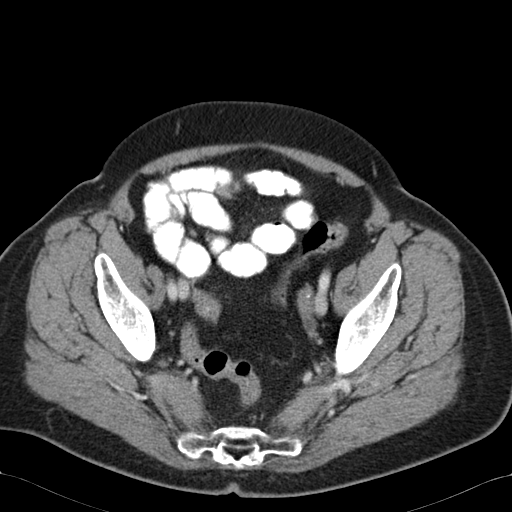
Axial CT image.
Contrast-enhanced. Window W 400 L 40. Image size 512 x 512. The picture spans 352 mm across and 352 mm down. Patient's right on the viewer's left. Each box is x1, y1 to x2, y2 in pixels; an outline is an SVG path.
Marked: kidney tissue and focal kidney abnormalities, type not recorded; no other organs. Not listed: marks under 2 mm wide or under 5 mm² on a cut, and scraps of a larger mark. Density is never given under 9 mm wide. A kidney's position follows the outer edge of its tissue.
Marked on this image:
The slice lies below the level of the kidney, by about 11 cm; no kidney tissue is cut.